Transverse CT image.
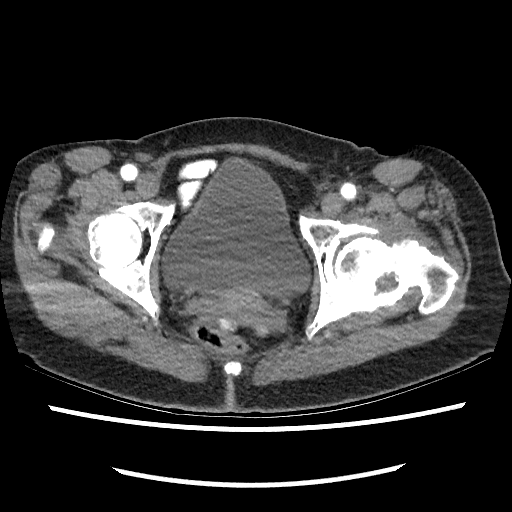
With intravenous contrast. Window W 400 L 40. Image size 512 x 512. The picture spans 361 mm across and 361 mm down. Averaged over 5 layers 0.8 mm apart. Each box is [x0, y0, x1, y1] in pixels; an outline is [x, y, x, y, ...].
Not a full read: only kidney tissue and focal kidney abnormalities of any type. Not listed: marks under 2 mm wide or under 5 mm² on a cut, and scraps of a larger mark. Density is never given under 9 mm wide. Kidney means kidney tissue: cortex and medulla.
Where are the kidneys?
The slice lies below the level of the kidneys, by about 14 cm; no kidney tissue is cut.
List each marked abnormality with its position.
None.